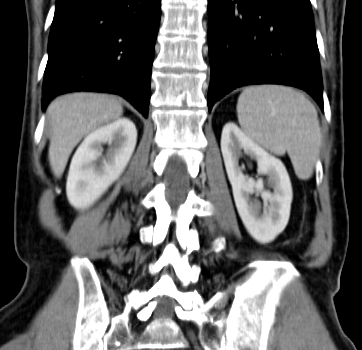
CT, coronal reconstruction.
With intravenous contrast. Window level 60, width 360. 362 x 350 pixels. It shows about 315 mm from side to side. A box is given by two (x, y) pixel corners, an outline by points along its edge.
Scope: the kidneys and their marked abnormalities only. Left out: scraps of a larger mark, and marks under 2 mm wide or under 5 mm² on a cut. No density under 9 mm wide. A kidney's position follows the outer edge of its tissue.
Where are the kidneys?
Right kidney tissue: (64, 115)-(139, 212). Left kidney tissue: (218, 119)-(295, 246).
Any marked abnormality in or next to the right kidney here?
None to list on this cut.
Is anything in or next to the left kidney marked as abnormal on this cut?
No. The left kidney shows no marked abnormality here.